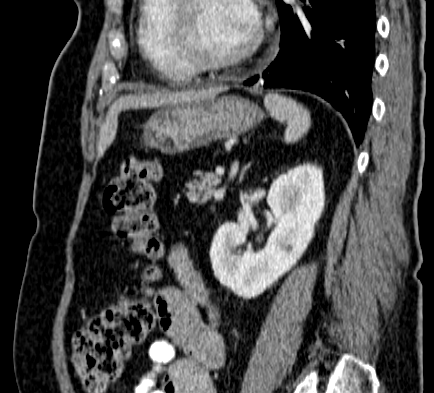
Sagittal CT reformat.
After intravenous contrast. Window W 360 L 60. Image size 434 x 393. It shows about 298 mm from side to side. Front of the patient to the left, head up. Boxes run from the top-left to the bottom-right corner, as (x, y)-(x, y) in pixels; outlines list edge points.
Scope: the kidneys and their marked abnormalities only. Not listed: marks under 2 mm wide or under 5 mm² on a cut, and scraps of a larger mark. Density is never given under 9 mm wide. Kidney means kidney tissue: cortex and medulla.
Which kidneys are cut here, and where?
The left renal parenchyma is at (208, 162)-(327, 299).
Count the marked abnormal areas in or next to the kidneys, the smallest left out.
One.
Abnormality of the left kidney, at (285, 244)-(294, 252); under 5 mm on this cut.